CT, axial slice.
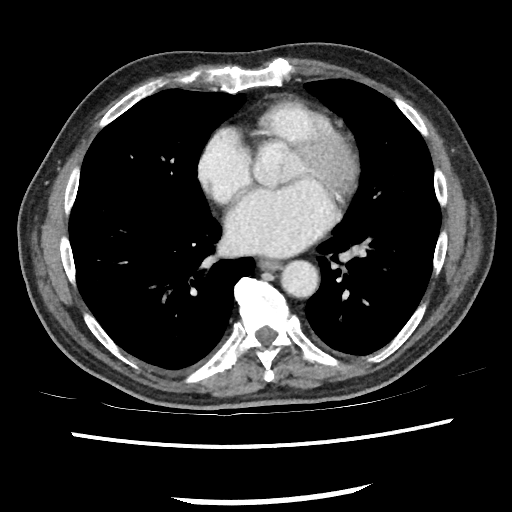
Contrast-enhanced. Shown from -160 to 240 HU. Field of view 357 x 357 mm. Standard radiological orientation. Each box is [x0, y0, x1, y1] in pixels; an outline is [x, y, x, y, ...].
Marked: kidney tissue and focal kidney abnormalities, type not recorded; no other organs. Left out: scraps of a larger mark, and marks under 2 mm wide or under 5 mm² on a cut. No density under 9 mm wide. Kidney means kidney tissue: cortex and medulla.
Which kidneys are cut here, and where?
No kidney is on this slice, which lies roughly 10 cm above the level of the kidneys.
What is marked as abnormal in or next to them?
None.